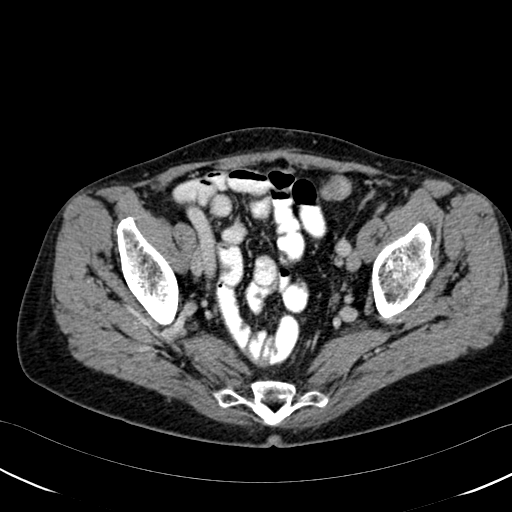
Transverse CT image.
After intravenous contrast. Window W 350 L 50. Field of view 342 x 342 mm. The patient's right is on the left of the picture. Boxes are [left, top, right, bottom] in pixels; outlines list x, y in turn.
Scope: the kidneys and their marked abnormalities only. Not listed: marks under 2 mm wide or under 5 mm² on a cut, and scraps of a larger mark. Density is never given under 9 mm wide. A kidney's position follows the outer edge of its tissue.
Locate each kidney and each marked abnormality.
The slice lies below the level of the kidneys, by roughly 10 cm; no kidney tissue is cut.